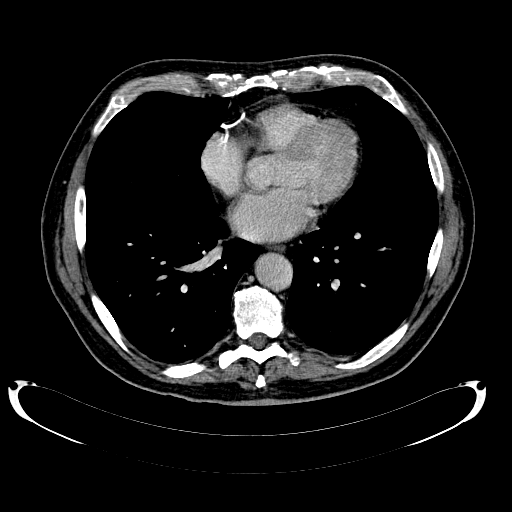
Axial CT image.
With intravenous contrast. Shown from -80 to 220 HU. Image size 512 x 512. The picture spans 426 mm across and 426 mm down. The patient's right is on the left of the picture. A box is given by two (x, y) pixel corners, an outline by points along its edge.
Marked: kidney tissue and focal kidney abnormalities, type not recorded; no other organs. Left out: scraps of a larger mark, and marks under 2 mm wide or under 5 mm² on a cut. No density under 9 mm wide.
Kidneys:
No kidney is on this slice, which lies about 9 cm above the level of the kidneys.